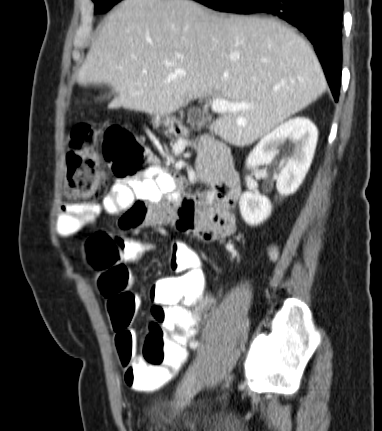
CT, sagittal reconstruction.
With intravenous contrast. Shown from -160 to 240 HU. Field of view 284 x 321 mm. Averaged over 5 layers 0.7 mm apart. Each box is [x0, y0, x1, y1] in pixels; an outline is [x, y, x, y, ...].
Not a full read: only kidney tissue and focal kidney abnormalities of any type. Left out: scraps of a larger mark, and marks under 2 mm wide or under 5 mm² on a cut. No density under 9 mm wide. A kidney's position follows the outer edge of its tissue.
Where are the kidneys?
Right kidney tissue: in two parts, outline [247, 191, 253, 191, 259, 195, 265, 196, 268, 198, 271, 203, 271, 212, 268, 218, 264, 222, 257, 226, 249, 225, 242, 217, 240, 210, 240, 201, 242, 194] and outline [295, 117, 306, 117, 317, 127, 318, 143, 315, 150, 315, 155, 311, 161, 309, 170, 305, 175, 304, 181, 295, 193, 284, 196, 280, 194, 277, 189, 277, 174, 280, 171, 285, 158, 291, 154, 291, 151, 293, 149, 292, 143, 289, 141, 282, 147, 280, 147, 277, 151, 278, 154, 275, 160, 269, 164, 249, 166, 248, 157, 263, 137, 274, 131, 280, 125, 283, 125, 287, 121, 290, 121].
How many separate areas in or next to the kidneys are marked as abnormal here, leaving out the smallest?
None.
No focal abnormality is marked in the right kidney on this image.